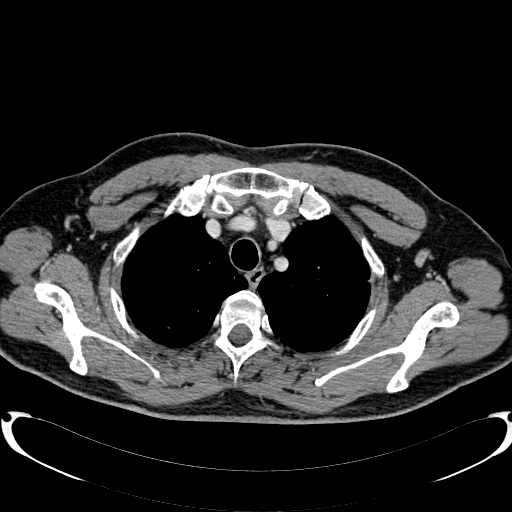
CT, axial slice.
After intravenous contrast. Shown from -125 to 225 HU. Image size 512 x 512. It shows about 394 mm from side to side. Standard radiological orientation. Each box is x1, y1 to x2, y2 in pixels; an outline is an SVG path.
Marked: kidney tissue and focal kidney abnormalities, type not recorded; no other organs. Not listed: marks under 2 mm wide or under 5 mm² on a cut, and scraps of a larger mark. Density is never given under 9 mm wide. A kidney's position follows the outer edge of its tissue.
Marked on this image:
This slice is roughly 22 cm above the level of the kidneys and shows no kidney.